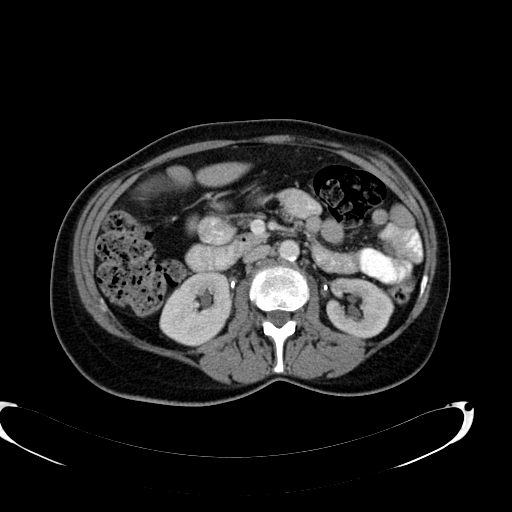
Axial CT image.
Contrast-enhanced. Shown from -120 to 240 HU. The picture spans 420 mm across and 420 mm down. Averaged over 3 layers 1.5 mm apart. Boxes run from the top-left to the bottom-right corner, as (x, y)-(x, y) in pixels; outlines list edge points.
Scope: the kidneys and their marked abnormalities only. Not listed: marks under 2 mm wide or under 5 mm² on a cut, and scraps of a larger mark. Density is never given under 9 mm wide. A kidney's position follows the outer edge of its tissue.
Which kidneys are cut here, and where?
Right kidney tissue: (158, 271)-(233, 348). Left kidney tissue: (325, 277)-(396, 341).
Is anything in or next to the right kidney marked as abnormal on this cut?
No. The right kidney shows no marked abnormality here.
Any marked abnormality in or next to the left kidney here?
No. No abnormality is recorded in the left kidney on this cut.